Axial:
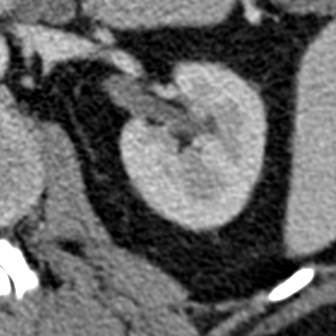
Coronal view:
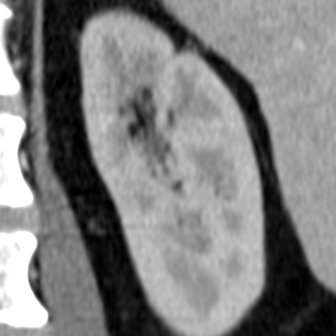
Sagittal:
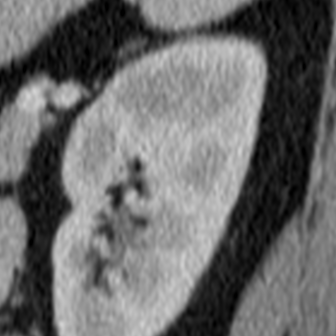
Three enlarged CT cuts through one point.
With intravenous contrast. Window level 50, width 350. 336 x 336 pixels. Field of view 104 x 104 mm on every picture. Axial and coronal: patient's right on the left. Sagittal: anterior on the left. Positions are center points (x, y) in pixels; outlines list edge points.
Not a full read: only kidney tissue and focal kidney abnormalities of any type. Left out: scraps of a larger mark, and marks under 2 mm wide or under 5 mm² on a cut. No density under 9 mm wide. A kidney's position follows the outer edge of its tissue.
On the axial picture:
Left kidney tissue: outline (178, 64) (214, 64) (218, 67) (225, 67) (232, 74) (241, 76) (254, 86) (264, 104) (266, 143) (264, 145) (264, 166) (261, 170) (261, 177) (254, 184) (252, 195) (247, 198) (244, 208) (227, 225) (220, 228) (187, 228) (180, 225) (178, 221) (161, 216) (134, 189) (134, 184) (127, 177) (124, 169) (124, 162) (122, 160) (122, 132) (124, 125) (133, 117) (147, 117) (152, 124) (160, 127) (164, 136) (172, 137) (174, 141) (182, 144) (189, 144) (195, 141) (201, 132) (201, 128) (206, 125) (206, 119) (182, 97) (179, 87) (172, 78) (172, 68); the slice crosses its middle third.
No focal abnormality is marked in the left kidney on this image.
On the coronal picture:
Left kidney tissue: outline (115, 9) (121, 9) (141, 17) (152, 25) (157, 26) (178, 50) (200, 56) (227, 86) (228, 91) (234, 95) (235, 101) (244, 115) (247, 131) (252, 139) (257, 169) (261, 177) (261, 195) (264, 204) (266, 276) (262, 295) (251, 311) (227, 335) (178, 335) (151, 306) (134, 267) (112, 194) (97, 169) (86, 131) (83, 105) (83, 74) (79, 42) (91, 17).
No focal lesion is recorded in the left kidney on this cut.
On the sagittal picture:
Left kidney tissue: outline (195, 37) (237, 37) (259, 47) (266, 66) (264, 96) (261, 111) (257, 116) (254, 145) (250, 150) (245, 178) (240, 184) (236, 202) (229, 213) (226, 226) (217, 247) (193, 289) (187, 304) (159, 335) (58, 335) (53, 310) (55, 264) (52, 256) (52, 245) (59, 227) (69, 212) (69, 202) (62, 183) (62, 156) (67, 148) (69, 138) (80, 116) (89, 104) (95, 101) (105, 86) (113, 80) (120, 69) (142, 55) (151, 54) (166, 45) (176, 45).
The left kidney shows no marked focal lesion here.